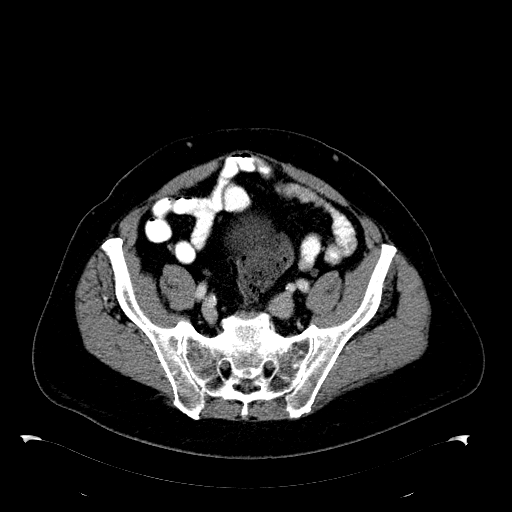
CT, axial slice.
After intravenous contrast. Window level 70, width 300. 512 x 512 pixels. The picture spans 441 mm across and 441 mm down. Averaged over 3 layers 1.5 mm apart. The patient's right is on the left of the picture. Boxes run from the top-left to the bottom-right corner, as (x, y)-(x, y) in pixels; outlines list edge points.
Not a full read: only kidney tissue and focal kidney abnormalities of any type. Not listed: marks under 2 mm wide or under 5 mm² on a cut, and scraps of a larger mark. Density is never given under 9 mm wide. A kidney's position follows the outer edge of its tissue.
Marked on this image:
This slice is about 10 cm below the level of the kidneys and shows no kidney.